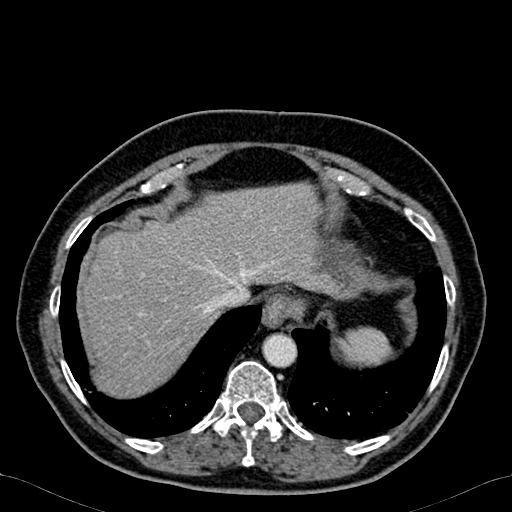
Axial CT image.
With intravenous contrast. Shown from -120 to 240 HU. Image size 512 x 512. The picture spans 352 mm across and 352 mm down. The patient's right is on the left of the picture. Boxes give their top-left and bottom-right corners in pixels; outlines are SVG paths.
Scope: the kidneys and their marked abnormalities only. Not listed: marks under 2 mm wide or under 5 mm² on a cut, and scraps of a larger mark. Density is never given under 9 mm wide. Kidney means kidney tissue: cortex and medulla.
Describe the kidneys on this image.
No kidney is on this slice, which lies about 5 cm above the level of the kidney.